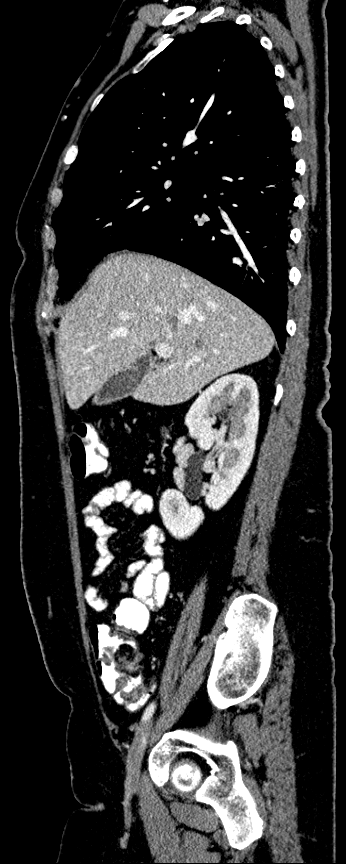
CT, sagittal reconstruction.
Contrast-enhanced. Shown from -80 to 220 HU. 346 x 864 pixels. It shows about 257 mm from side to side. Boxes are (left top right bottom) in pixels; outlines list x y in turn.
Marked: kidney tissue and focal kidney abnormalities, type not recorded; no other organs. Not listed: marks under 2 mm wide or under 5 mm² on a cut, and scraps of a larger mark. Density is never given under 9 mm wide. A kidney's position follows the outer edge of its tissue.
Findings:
Right kidney tissue: in two parts, outline (168 489 174 489 180 492 186 497 192 506 198 507 203 511 202 526 190 538 182 539 174 537 171 535 161 521 159 515 158 501 162 494) and outline (235 373 252 377 258 385 259 427 257 432 257 442 253 452 252 462 250 464 249 469 245 473 244 478 239 484 239 487 235 495 230 499 223 509 210 509 206 504 206 493 211 482 213 469 218 464 220 451 216 445 213 445 208 450 199 448 188 435 188 430 185 426 185 418 192 403 216 379).
No focal abnormality is marked in the right kidney on this image.